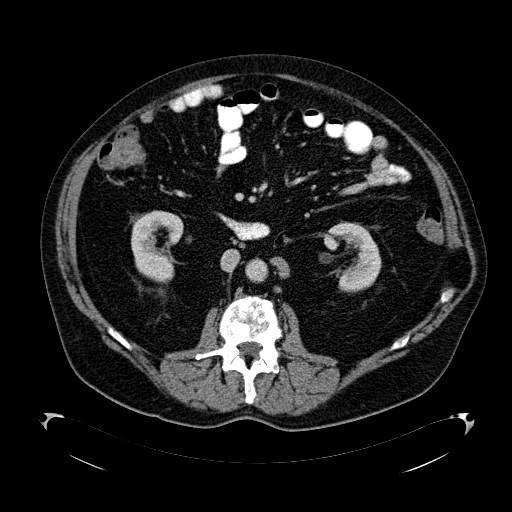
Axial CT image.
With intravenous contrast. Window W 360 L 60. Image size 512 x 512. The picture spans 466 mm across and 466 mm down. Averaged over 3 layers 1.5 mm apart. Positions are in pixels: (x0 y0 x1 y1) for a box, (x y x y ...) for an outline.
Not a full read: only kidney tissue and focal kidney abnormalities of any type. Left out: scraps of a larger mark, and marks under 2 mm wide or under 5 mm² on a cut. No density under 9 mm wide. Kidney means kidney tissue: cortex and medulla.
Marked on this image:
Right kidney (129 209 186 284). Left kidney (322 221 383 294).
No focal abnormality is marked in the left kidney on this image.